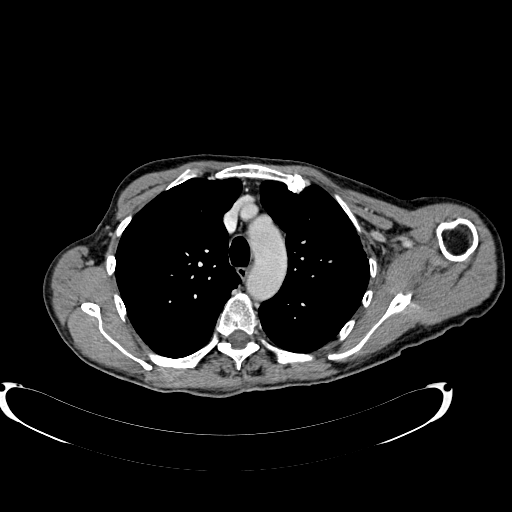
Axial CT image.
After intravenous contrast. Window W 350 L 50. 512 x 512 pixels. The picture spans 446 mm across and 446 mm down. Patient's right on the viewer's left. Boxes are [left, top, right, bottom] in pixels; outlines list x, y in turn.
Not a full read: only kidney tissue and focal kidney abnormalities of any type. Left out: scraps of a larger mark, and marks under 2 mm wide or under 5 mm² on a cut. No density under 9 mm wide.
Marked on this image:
This slice is roughly 21 cm above the level of the kidneys and shows no kidney.